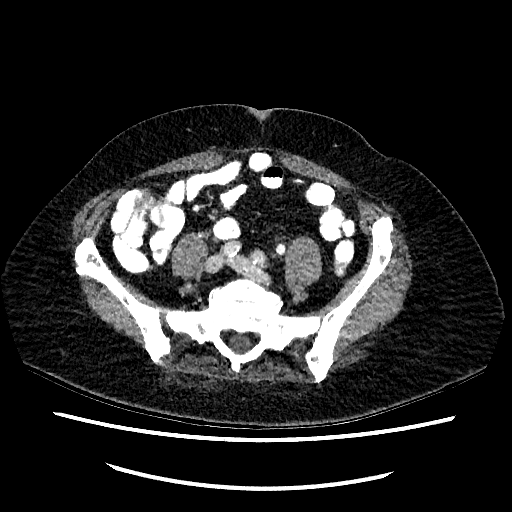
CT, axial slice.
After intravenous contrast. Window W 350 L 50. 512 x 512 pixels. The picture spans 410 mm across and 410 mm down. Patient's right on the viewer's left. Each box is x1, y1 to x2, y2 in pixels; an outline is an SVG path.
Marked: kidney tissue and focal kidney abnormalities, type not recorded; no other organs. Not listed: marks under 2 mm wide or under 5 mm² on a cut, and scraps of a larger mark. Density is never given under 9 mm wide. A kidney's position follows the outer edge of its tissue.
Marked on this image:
No kidney is on this slice, which lies less than 3 cm below the level of the kidneys.